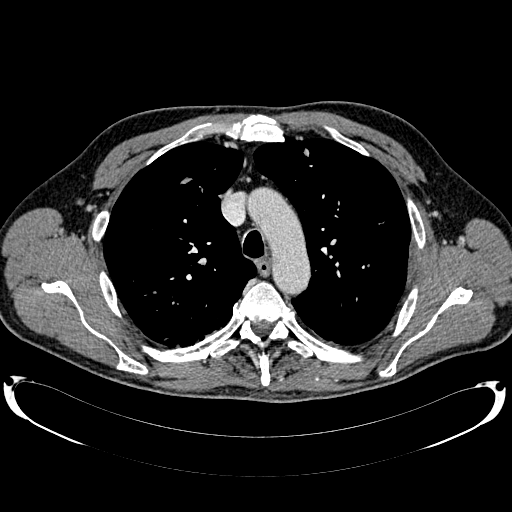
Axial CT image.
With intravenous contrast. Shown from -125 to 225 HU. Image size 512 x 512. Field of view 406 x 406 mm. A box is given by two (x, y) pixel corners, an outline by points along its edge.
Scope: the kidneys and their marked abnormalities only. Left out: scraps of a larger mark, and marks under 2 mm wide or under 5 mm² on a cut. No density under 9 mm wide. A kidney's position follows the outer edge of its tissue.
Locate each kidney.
The slice lies above the level of the kidneys, by about 21 cm; no kidney tissue is cut.
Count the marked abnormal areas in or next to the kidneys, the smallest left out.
None.